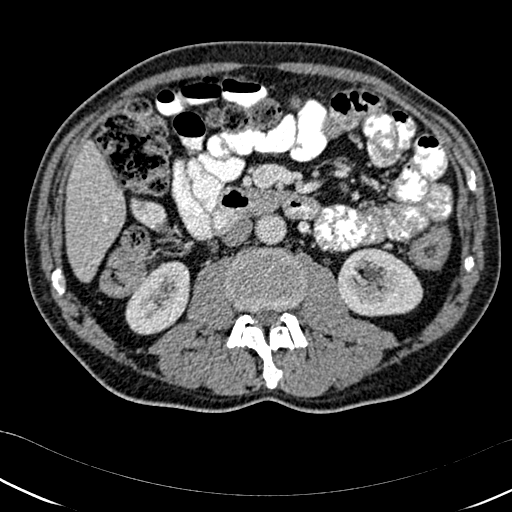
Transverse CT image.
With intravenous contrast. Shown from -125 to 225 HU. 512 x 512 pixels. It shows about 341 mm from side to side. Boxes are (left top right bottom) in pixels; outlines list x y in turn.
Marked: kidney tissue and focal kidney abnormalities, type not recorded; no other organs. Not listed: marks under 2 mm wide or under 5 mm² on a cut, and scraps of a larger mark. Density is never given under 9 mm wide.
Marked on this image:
Right kidney tissue: (124 259 191 335); the slice crosses its lower pole. Left kidney tissue: (336 246 425 317).
The right kidney shows no marked abnormality here.